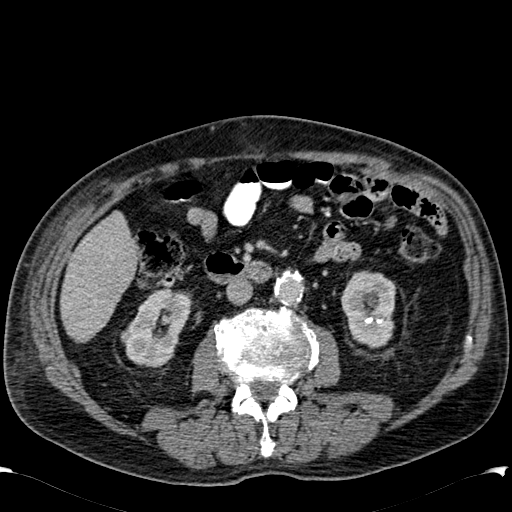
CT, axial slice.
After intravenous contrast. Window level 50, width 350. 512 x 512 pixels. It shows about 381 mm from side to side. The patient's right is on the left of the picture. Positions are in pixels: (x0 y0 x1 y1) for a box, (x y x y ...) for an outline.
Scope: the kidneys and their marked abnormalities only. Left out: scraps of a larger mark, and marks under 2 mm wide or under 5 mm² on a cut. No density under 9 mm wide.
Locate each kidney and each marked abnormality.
Right kidney (119 287 193 369). Left kidney (340 270 397 349), at the level of its lower pole.
The right kidney shows no marked abnormality here.